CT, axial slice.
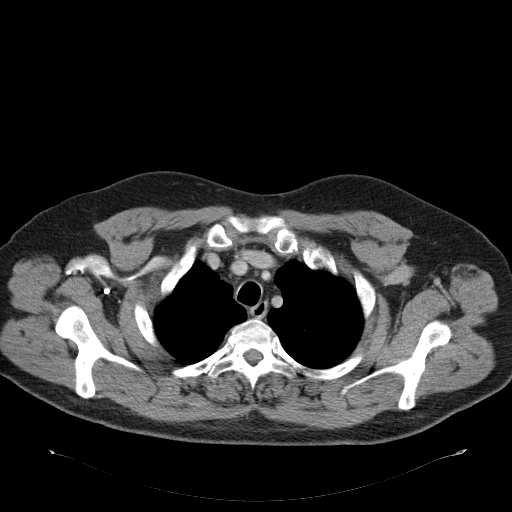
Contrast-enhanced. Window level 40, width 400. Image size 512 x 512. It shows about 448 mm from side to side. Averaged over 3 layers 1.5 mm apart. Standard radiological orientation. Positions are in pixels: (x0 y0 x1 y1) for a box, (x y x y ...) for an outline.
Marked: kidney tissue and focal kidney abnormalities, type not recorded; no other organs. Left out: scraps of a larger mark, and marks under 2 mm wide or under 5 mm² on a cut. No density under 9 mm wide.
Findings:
The slice lies above the level of the kidneys, by roughly 25 cm; no kidney tissue is cut.